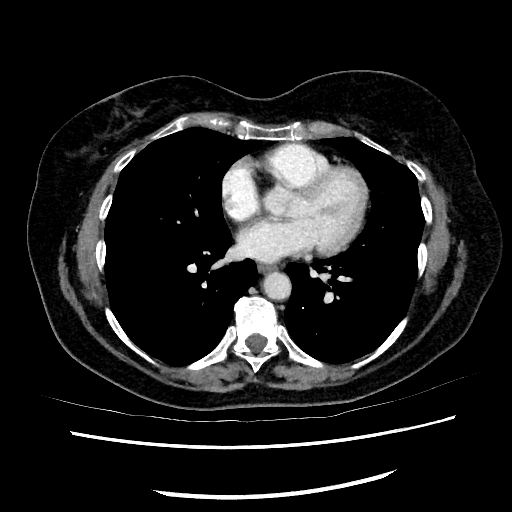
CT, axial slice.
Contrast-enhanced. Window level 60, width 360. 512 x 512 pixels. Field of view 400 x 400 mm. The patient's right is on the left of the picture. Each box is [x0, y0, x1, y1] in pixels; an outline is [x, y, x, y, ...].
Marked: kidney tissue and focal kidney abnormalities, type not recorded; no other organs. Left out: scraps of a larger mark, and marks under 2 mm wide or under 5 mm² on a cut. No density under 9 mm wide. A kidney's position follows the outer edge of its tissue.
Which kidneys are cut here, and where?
No kidney is on this slice, which lies roughly 9 cm above the level of the kidneys.
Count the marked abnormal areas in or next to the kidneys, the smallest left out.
None.